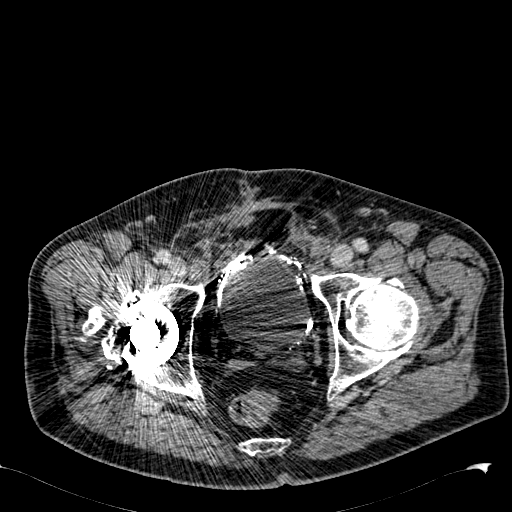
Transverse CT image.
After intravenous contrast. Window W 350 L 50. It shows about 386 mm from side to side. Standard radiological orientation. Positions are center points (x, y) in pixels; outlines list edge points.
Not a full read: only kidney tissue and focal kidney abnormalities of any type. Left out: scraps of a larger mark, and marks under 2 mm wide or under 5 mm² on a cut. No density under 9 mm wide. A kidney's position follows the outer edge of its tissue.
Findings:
No kidney is on this slice, which lies about 14 cm below the level of the kidney.